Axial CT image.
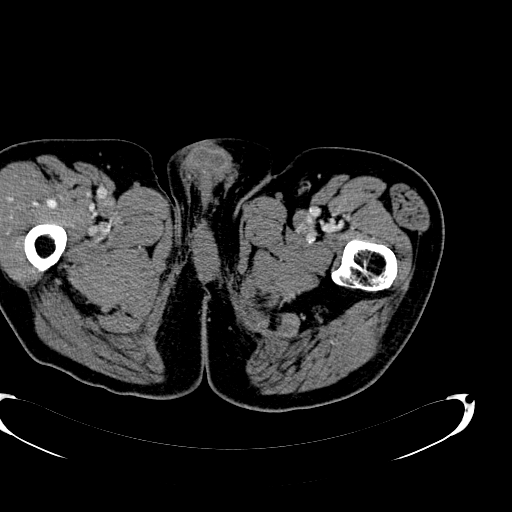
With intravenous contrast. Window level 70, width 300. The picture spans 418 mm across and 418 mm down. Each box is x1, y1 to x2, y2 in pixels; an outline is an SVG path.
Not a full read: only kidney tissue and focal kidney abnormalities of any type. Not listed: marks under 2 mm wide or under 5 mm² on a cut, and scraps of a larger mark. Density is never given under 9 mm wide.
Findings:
The slice lies below the level of the kidneys, by roughly 23 cm; no kidney tissue is cut.